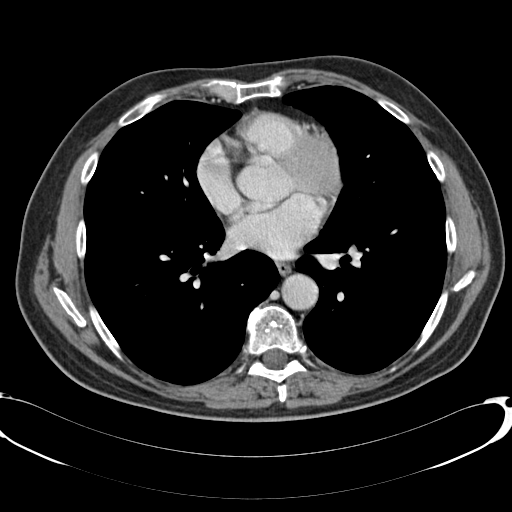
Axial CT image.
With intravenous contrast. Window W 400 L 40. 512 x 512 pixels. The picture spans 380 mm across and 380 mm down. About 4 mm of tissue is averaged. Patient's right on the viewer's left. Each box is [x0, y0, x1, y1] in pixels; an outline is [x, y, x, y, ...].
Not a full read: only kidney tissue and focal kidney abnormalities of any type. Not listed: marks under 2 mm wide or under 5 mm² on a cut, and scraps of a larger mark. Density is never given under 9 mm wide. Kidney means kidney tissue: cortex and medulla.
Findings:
No kidney is on this slice, which lies roughly 9 cm above the level of the kidneys.